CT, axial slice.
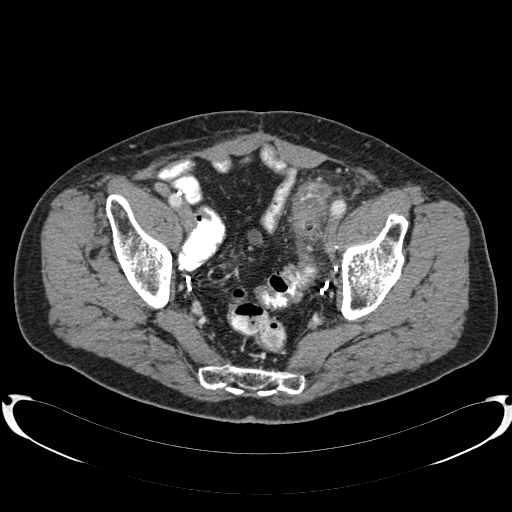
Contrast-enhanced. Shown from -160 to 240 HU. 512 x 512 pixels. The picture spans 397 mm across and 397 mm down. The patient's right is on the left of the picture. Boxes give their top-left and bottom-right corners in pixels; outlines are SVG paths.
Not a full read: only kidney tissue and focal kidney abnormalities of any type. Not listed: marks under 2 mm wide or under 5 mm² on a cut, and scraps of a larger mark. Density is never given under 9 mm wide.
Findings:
This slice is about 12 cm below the level of the kidneys and shows no kidney.